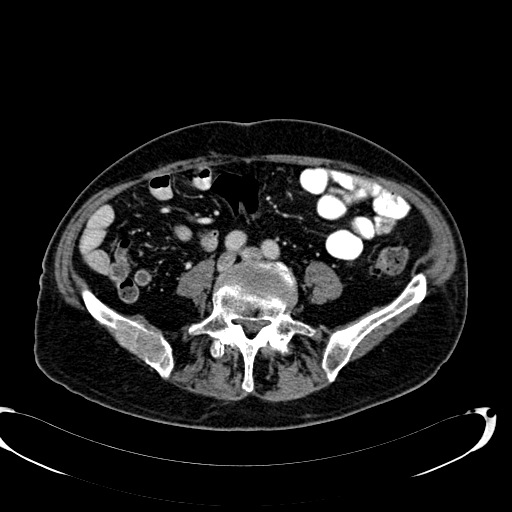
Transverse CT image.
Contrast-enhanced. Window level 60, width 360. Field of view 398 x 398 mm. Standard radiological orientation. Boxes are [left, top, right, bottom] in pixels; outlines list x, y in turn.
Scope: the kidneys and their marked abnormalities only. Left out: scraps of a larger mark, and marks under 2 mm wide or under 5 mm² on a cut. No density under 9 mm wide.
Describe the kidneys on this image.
This slice is roughly 5 cm below the level of the kidneys and shows no kidney.